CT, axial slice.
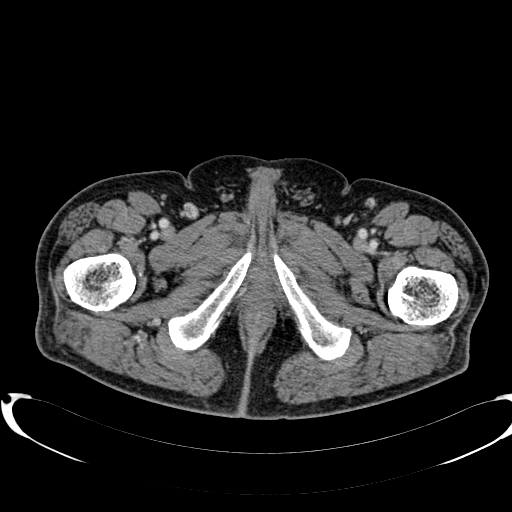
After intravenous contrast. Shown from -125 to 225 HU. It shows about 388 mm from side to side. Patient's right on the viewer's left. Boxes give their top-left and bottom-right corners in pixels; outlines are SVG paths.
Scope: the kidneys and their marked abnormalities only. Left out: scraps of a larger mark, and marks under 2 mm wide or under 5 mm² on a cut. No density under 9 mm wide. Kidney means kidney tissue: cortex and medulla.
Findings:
No kidney is on this slice, which lies about 21 cm below the level of the kidneys.